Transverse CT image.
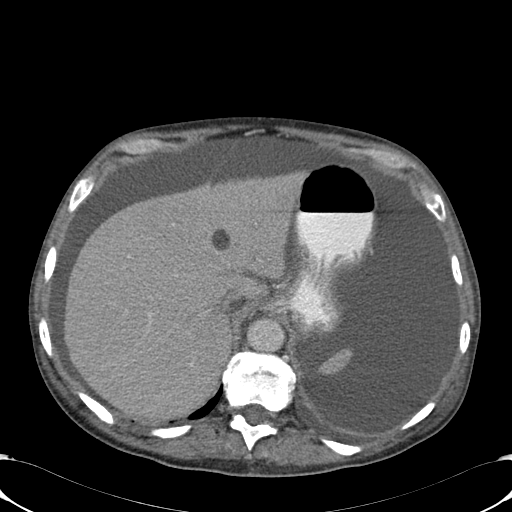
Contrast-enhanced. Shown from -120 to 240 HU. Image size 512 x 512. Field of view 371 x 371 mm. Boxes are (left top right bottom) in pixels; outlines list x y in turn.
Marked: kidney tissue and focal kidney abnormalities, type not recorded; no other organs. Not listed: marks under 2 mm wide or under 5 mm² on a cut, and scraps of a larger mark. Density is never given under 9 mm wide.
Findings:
No kidney is on this slice, which lies about 5 cm above the level of the kidneys.